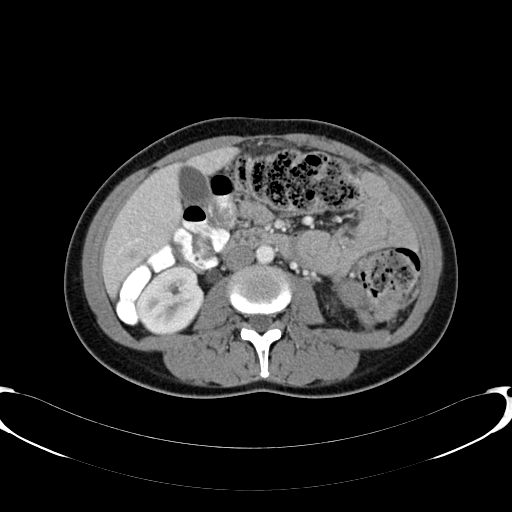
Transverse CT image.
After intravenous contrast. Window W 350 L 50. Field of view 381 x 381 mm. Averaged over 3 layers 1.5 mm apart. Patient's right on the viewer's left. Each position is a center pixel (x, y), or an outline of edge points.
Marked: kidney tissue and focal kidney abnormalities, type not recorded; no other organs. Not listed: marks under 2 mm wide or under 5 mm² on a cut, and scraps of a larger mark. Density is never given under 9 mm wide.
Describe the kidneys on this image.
Right kidney tissue: outline (180, 267) (189, 268) (196, 274) (197, 284) (203, 293) (202, 306) (193, 319) (180, 330) (172, 333) (152, 332) (141, 322) (140, 318) (137, 315) (137, 302) (146, 288) (155, 278) (168, 270). On the left, this cut meets only the abnormality; it joins the kidney tissue on other slices.
- Abnormality of the left kidney, 4.0 x 1.8 cm, outline (343, 280) (350, 281) (353, 284) (355, 284) (362, 289) (364, 289) (366, 293) (366, 299) (362, 307) (364, 311) (369, 316) (371, 316) (372, 327) (363, 326) (360, 319) (357, 316) (356, 311) (352, 309) (348, 309) (344, 304) (339, 293) (339, 283); about 50 HU inside.
The right kidney shows no marked abnormality here.